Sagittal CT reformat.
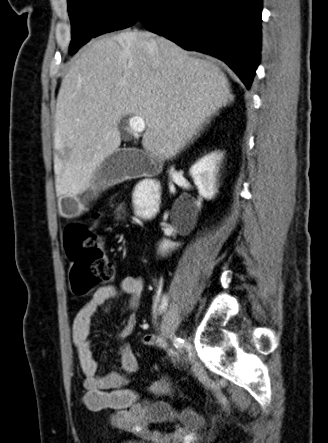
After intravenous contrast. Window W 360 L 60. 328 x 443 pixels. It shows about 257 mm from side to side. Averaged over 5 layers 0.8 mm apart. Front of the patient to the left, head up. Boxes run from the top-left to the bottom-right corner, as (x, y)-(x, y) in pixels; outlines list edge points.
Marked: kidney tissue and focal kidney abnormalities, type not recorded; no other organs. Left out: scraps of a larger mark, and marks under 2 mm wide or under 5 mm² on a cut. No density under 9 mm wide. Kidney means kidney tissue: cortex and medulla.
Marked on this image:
Right kidney tissue: outline (212, 153) (217, 154) (218, 156) (218, 165) (215, 173) (215, 184) (216, 185) (213, 196) (210, 198) (206, 198) (201, 195) (199, 187) (195, 183) (195, 178) (191, 169) (198, 160) (202, 159).
No abnormality is recorded in the right kidney on this cut.